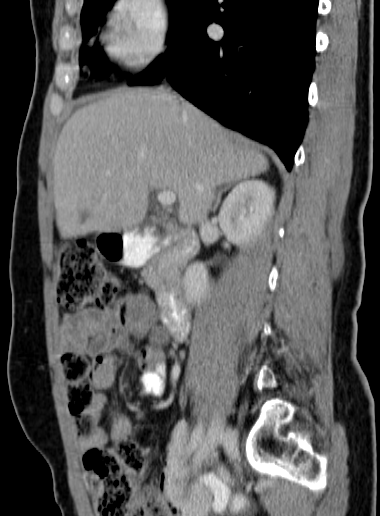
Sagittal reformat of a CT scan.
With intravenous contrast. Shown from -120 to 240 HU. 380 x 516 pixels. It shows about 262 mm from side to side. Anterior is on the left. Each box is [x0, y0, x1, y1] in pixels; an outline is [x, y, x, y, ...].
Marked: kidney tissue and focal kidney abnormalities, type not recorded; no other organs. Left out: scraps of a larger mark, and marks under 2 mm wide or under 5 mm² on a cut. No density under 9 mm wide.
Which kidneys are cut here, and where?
Right kidney tissue: in two parts, outline [193, 263, 202, 263, 207, 268, 208, 280, 209, 281, 207, 293, 204, 295, 204, 297, 200, 303, 197, 305, 193, 305, 189, 302, 189, 300, 186, 296, 186, 288, 184, 283, 185, 274] and outline [253, 179, 264, 181, 275, 192, 275, 196, 273, 209, 271, 211, 272, 211, 264, 222, 262, 228, 250, 243, 247, 246, 244, 246, 230, 242, 228, 240, 226, 234, 221, 228, 219, 213, 224, 202, 229, 197, 231, 192, 240, 183, 244, 183, 246, 181].
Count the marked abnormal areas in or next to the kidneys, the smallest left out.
None.
No focal lesion is recorded in the right kidney on this cut.